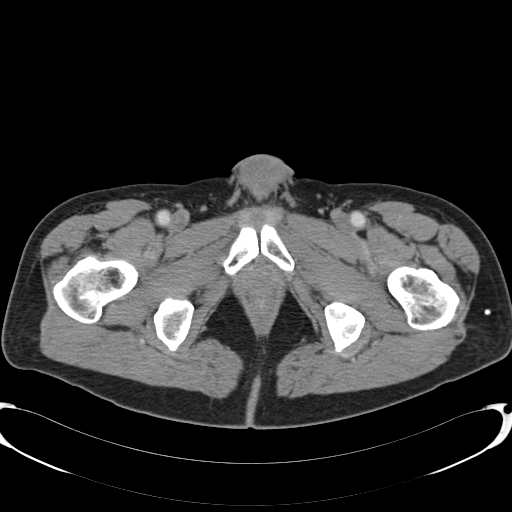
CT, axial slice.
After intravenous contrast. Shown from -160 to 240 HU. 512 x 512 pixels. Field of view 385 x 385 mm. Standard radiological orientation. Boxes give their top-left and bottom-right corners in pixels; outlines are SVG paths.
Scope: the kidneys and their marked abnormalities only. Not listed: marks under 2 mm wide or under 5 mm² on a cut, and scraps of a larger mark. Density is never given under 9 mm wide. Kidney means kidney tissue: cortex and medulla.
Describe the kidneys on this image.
No kidney is on this slice, which lies about 19 cm below the level of the kidneys.